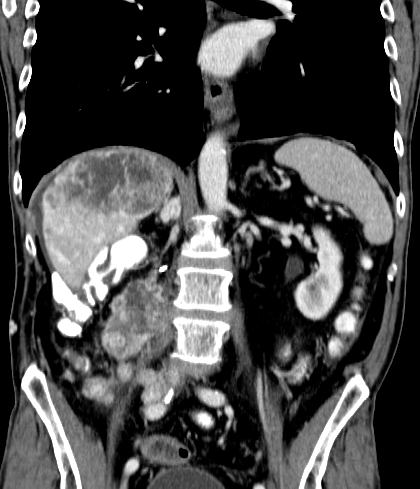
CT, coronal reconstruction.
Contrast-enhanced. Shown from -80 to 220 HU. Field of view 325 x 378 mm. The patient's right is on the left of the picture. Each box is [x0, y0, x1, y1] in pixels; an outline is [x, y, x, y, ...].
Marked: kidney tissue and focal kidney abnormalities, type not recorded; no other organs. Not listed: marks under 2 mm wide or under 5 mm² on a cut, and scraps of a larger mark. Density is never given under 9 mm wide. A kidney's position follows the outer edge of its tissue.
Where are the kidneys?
No right kidney on this image. Left kidney tissue: outline [314, 227, 322, 227, 327, 230, 338, 245, 342, 253, 342, 263, 340, 267, 342, 274, 342, 288, 339, 297, 330, 310, 330, 312, 323, 319, 317, 321, 309, 320, 305, 317, 296, 305, 295, 301, 295, 291, 297, 286, 301, 281, 306, 279, 316, 269, 318, 265, 317, 244, 313, 236].
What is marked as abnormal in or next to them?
The left kidney shows no marked abnormality here.